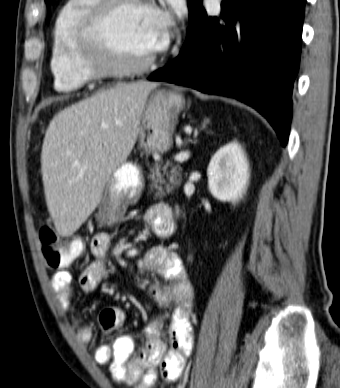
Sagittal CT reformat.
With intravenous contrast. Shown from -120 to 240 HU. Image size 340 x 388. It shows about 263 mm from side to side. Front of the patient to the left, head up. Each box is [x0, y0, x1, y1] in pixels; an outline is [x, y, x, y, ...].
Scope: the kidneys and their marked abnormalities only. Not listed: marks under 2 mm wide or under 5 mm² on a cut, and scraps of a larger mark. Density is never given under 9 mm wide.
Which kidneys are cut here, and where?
The left renal parenchyma is at [205, 139, 251, 204].
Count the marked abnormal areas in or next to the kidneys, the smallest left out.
None.
The left kidney shows no marked focal abnormality here.